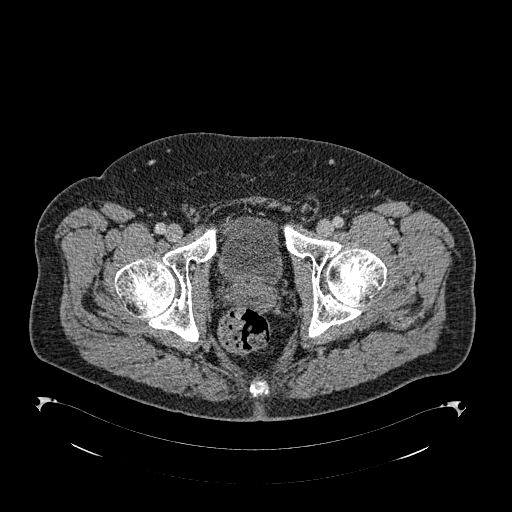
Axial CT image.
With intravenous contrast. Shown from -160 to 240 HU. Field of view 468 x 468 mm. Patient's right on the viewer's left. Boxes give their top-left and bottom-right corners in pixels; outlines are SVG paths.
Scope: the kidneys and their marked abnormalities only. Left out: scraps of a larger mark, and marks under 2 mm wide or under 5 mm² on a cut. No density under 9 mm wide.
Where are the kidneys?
This slice is about 22 cm below the level of the kidneys and shows no kidney.
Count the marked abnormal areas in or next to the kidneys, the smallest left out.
None.